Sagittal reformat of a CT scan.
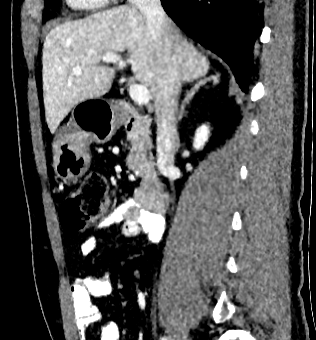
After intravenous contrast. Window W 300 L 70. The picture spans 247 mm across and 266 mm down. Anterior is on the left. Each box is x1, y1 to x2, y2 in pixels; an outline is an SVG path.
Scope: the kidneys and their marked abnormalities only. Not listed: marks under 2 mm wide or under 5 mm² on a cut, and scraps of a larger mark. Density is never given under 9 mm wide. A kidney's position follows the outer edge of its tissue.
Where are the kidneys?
Right kidney tissue: outline M202 126H205L210 131V135L207 139V142L199 149L194 147L193 139L196 131Z.
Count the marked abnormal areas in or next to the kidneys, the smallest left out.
None.
The right kidney shows no marked focal abnormality here.